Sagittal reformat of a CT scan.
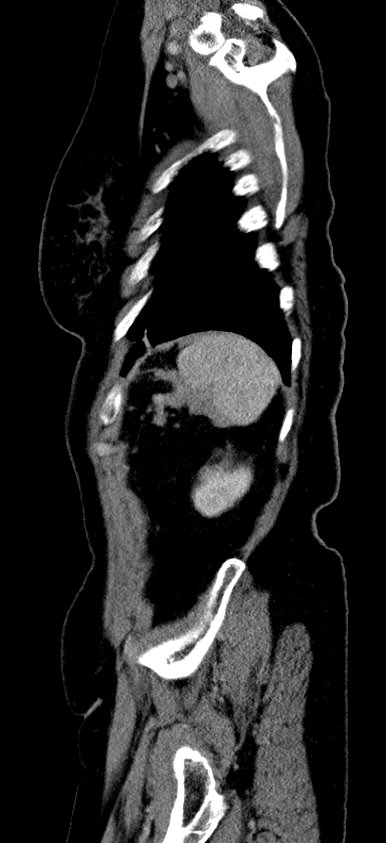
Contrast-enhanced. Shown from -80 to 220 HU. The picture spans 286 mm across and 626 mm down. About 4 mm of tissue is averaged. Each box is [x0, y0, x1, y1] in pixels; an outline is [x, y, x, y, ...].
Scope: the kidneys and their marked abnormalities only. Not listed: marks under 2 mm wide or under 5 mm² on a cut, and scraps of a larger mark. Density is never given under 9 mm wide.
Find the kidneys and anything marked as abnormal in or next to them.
Left kidney tissue: outline [235, 463, 247, 463, 254, 471, 249, 483, 249, 487, 240, 498, 239, 502, 231, 505, 215, 516, 209, 516, 201, 513, 195, 507, 192, 497, 193, 492, 200, 485, 198, 481, 198, 473, 203, 467, 231, 467].
No focal abnormality is marked in the left kidney on this image.